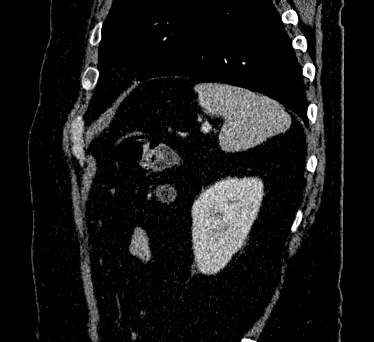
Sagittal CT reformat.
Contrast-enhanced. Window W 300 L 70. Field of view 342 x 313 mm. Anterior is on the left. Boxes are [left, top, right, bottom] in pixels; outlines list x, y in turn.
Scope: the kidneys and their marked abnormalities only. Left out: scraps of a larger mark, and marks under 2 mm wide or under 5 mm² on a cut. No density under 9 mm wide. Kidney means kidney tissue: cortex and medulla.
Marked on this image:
Left kidney tissue: [189, 175, 266, 278].
The left kidney shows no marked lesion here.